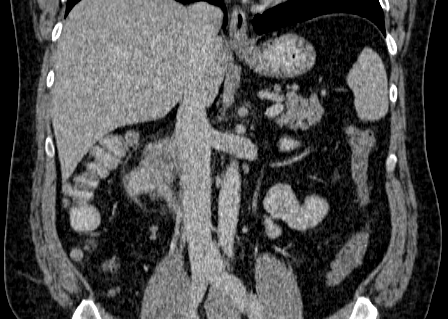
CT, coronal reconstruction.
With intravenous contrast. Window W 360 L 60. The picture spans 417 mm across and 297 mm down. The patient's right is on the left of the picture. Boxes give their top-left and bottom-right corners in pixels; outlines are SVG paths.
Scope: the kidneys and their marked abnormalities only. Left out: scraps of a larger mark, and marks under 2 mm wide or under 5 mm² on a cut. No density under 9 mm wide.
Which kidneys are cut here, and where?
Right kidney tissue: in two parts, outline M146 146L151 147L147 151L146 154L143 157V158L145 161L141 163L146 166H151L149 171L151 177H149L148 179L152 182L153 187H159L158 190L160 195L153 196L147 192H144L137 198H133L126 188V185L128 183L130 177L134 173L144 148Z and outline M179 152L182 153L181 163L175 173V176L173 178V180H171L170 177L173 176L170 172L173 169L171 167L172 164H178H179L178 163H166L165 162L166 160L163 158L164 156H171L172 155L171 153H178Z. The left kidney is not seen on this cut.
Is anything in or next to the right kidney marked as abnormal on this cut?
Yes. Focal lesion of the right kidney, medial part, 48 x 35 mm, outline M154 142H172L175 144L174 145L178 148L179 152L172 153L171 154L173 156H166L160 158L165 159L167 163H179L173 164L172 166L169 167L173 170L169 172L173 177L170 178L172 180L171 184L164 187L170 189L167 193H159L158 189L160 188L152 187L153 183L148 180V177L151 176L149 171L152 167L140 163H142L145 160L143 156L146 153V151L152 148L148 146Z; about 65 HU inside, similar to the adjacent parenchyma (65 HU).
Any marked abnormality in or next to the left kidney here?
No.